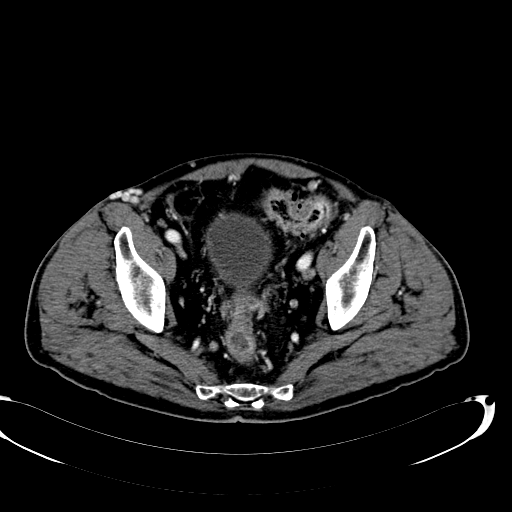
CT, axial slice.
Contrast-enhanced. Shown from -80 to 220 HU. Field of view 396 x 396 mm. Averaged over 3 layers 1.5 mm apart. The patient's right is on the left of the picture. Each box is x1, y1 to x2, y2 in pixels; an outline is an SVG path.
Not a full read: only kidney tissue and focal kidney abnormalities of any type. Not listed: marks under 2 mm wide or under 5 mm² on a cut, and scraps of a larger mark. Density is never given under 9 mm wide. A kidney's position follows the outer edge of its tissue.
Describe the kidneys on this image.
This slice is roughly 12 cm below the level of the kidney and shows no kidney.